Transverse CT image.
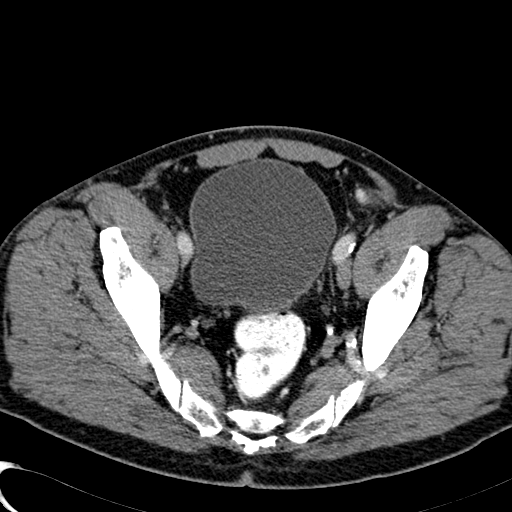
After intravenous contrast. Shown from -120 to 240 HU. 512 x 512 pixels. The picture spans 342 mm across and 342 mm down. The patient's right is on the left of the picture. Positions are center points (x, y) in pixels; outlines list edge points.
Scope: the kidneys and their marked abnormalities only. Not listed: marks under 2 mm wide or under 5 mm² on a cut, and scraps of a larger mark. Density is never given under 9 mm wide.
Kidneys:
This slice is roughly 11 cm below the level of the kidneys and shows no kidney.